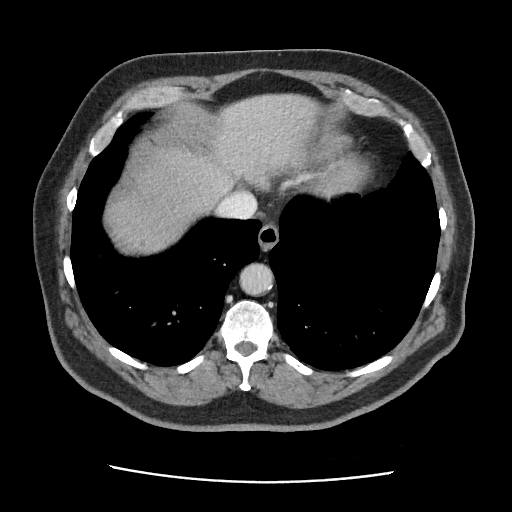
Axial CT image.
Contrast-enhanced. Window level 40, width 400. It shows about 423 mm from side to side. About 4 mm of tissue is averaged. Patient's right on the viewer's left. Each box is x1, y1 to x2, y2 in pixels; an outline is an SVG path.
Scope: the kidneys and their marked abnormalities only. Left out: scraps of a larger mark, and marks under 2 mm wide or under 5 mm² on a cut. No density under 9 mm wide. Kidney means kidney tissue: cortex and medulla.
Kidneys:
No kidney is on this slice, which lies roughly 5 cm above the level of the kidneys.